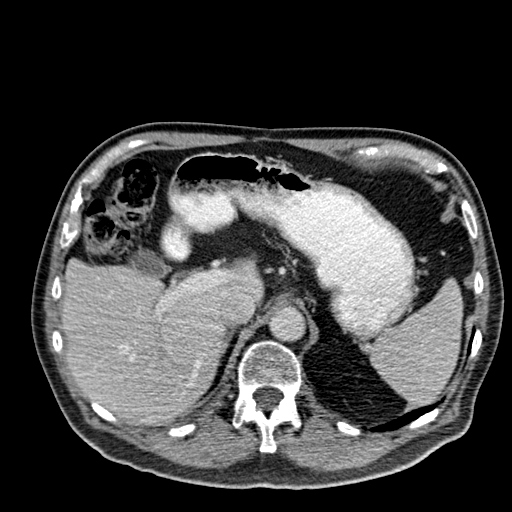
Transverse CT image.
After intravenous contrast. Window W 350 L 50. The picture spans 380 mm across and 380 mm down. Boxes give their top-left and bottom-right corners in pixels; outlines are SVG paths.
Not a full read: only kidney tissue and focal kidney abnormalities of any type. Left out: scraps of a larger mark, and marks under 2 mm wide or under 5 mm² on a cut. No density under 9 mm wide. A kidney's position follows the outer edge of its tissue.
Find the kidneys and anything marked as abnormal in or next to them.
No kidney is on this slice, which lies less than 3 cm above the level of the kidney.